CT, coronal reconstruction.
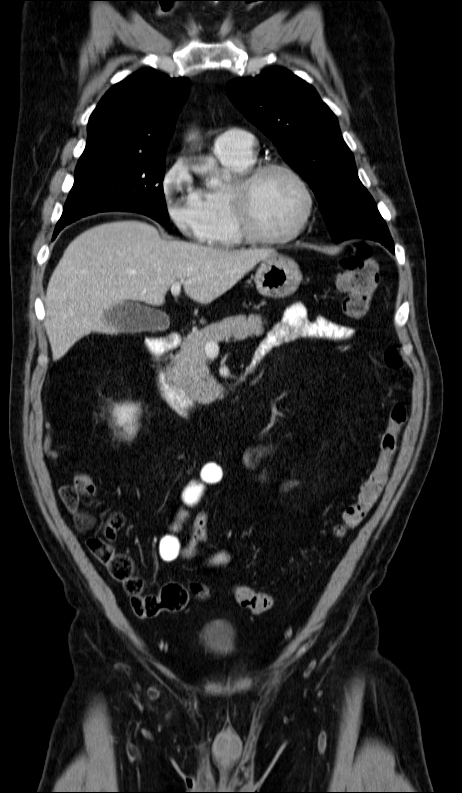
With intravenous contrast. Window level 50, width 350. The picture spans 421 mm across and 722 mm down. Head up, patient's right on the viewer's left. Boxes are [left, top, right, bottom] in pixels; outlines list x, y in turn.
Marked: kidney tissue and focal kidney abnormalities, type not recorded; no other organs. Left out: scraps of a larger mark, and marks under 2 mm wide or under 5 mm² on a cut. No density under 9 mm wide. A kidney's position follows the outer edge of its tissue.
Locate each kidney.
Right kidney tissue: outline [115, 404, 138, 404, 139, 407, 139, 422, 136, 425, 135, 432, 131, 435, 125, 433, 125, 428, 122, 427, 115, 421, 113, 412, 113, 407, 115, 406]. No left kidney on this image.
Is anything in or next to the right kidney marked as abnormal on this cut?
No. No focal abnormality is marked in the right kidney on this image.
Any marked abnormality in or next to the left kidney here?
No.